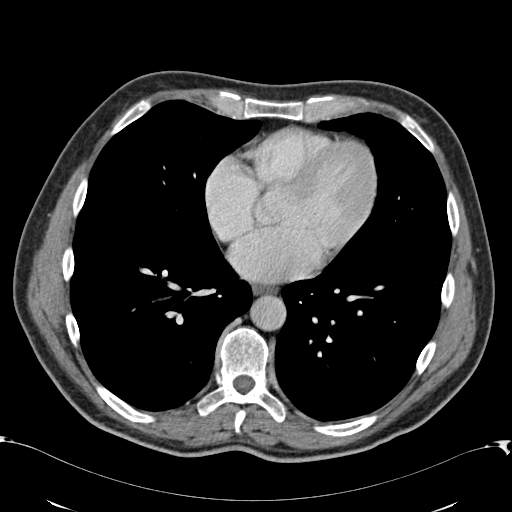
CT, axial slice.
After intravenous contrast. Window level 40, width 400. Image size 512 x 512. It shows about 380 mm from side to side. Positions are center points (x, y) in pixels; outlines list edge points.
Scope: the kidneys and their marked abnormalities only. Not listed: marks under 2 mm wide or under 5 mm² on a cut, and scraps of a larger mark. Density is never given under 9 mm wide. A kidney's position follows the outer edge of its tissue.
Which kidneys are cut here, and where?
The slice lies above the level of the kidneys, by roughly 7 cm; no kidney tissue is cut.
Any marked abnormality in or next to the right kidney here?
No.
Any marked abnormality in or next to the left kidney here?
No.